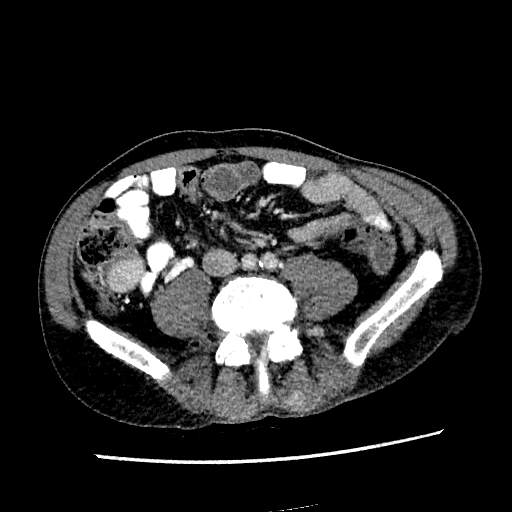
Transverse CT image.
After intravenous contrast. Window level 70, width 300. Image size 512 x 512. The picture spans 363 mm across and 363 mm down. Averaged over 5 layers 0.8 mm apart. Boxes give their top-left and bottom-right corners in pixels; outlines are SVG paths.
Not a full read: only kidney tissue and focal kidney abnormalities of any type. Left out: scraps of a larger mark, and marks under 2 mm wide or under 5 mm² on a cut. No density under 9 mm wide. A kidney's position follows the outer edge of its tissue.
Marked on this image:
The slice lies below the level of the kidneys, by less than 3 cm; no kidney tissue is cut.